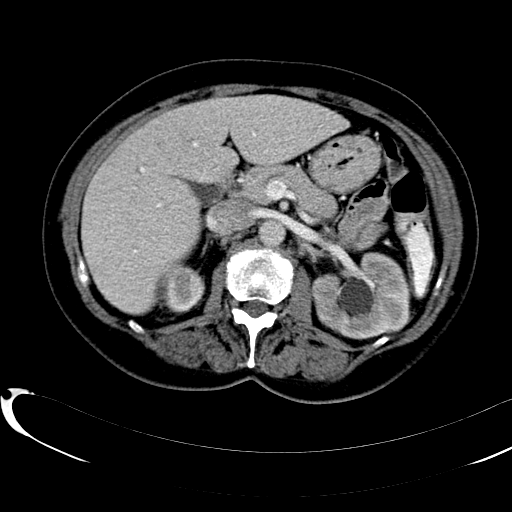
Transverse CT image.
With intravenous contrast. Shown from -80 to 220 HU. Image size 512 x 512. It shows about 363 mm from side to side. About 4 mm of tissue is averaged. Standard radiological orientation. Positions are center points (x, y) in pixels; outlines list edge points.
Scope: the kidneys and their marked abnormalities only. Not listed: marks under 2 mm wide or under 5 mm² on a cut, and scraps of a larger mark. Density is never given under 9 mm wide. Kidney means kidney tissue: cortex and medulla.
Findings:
Right kidney tissue: outline (177, 269) (187, 269) (193, 272) (202, 280) (204, 285) (204, 291) (199, 301) (189, 310) (186, 311) (173, 310) (167, 302) (165, 296) (165, 288) (169, 276) (172, 271). Left kidney tissue: outline (368, 253) (379, 253) (389, 258) (396, 264) (403, 274) (409, 293) (408, 320) (407, 324) (405, 324) (405, 327) (403, 326) (397, 331) (386, 335) (368, 338) (364, 340) (357, 340) (354, 338) (345, 337) (327, 326) (321, 320) (315, 308) (313, 286) (314, 283) (322, 276) (332, 275) (340, 281) (339, 295) (341, 306) (351, 314) (359, 314) (366, 311) (371, 306) (374, 296) (374, 282) (373, 280) (371, 284) (361, 273) (362, 260) (364, 256).
No focal abnormality is marked in either kidney on this image.